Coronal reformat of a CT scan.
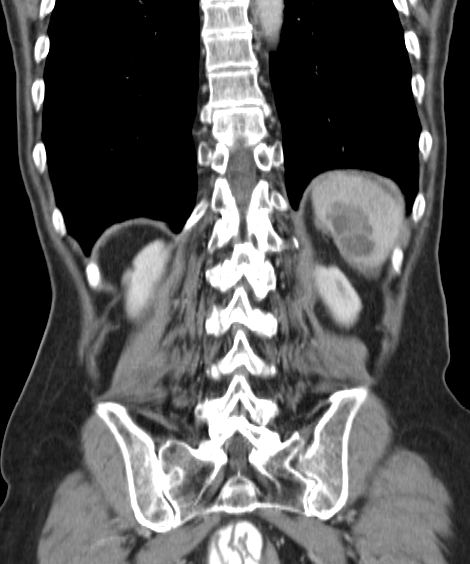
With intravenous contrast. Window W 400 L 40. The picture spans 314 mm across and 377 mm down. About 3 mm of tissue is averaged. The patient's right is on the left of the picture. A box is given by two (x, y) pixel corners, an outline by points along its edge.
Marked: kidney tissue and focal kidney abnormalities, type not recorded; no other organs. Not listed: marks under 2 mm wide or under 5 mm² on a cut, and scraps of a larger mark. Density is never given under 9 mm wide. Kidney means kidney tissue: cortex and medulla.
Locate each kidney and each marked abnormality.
Right kidney tissue: outline (155, 242) (160, 242) (169, 250) (169, 258) (163, 276) (157, 285) (153, 295) (143, 310) (138, 315) (130, 316) (128, 314) (127, 309) (127, 288) (123, 280) (124, 276) (127, 271) (132, 268) (135, 259) (142, 250) (145, 249) (148, 245). Left kidney tissue: outline (319, 267) (338, 269) (346, 277) (350, 286) (358, 296) (361, 303) (361, 308) (356, 318) (350, 324) (341, 324) (337, 321) (324, 303) (319, 283) (317, 280).
No focal abnormality is marked in either kidney on this image.